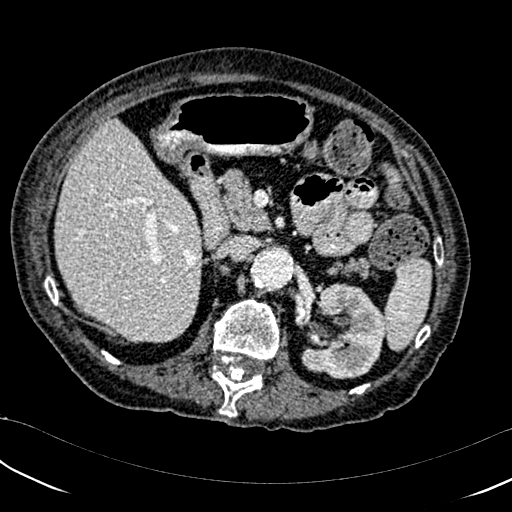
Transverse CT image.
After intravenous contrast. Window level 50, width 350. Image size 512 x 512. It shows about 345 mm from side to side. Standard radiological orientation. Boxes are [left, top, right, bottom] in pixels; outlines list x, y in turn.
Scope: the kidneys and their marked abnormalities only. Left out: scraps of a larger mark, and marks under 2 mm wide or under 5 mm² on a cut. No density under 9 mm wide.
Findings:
The right kidney is absent. Left kidney tissue: [299, 283, 387, 380], cut through its mid portion.